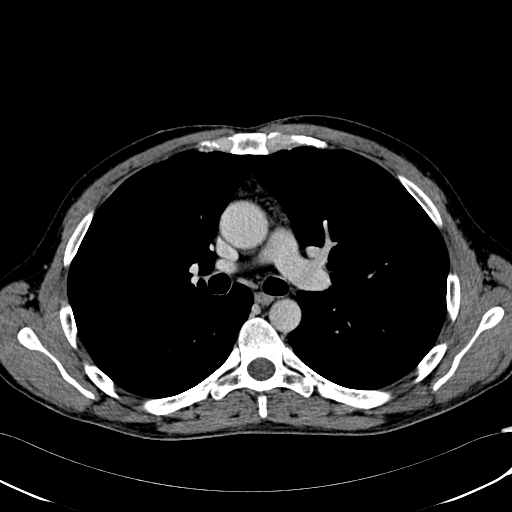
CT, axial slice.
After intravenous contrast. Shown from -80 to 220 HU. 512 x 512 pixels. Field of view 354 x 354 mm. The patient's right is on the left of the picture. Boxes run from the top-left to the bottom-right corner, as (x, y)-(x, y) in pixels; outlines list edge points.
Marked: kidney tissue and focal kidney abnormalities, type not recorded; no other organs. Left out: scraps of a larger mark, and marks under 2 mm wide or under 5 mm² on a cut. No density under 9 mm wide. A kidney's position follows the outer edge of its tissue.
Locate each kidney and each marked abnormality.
No kidney is on this slice, which lies roughly 18 cm above the level of the kidneys.